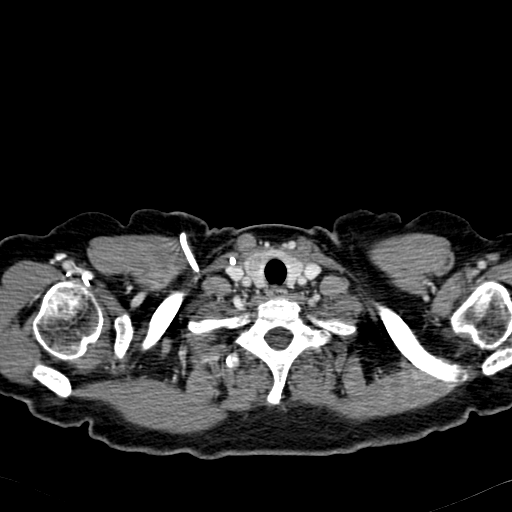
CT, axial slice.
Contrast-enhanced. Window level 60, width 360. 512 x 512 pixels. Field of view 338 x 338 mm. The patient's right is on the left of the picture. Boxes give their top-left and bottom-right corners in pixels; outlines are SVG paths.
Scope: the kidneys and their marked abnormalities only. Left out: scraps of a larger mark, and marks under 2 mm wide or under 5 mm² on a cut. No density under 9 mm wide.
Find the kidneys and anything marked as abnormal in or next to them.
This slice is about 23 cm above the level of the kidneys and shows no kidney.